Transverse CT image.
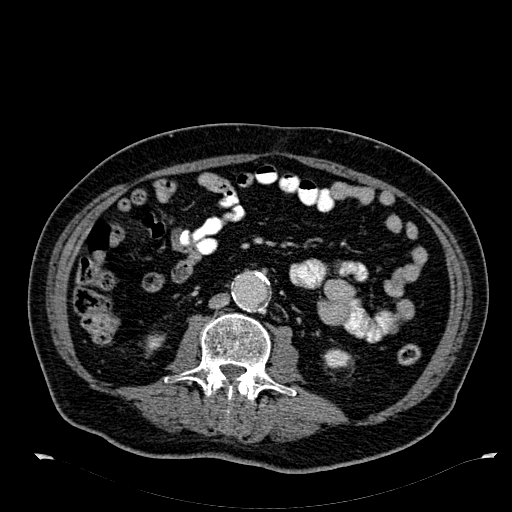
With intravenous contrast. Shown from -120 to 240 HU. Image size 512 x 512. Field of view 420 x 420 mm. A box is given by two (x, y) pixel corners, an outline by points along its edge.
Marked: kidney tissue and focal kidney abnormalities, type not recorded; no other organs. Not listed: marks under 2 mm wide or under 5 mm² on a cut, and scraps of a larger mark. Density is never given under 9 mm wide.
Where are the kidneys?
The right renal parenchyma is at (143, 331)-(165, 354); the slice crosses its lower third. Left kidney tissue: (322, 347)-(354, 371); the slice crosses its lower third.
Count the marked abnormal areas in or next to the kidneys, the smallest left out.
One.
Focal abnormality of the left kidney, lateral part, 8 by 7 mm, at (345, 358)-(356, 368).
The right kidney shows no marked focal abnormality here.